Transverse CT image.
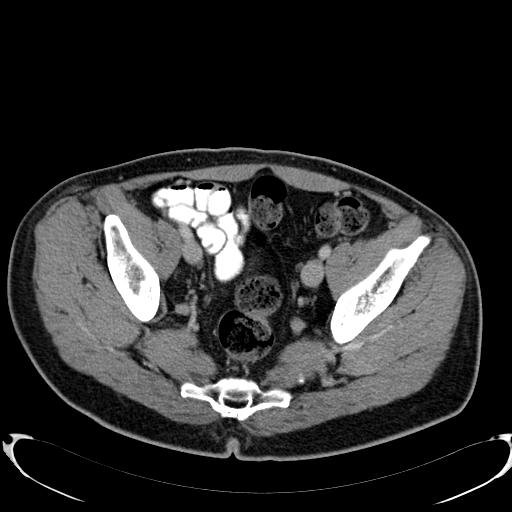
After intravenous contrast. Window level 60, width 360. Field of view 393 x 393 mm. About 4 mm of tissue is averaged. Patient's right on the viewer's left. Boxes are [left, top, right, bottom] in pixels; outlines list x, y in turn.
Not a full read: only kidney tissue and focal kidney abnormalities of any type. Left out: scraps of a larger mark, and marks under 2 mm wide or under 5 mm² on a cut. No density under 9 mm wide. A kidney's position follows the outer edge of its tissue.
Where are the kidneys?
This slice is roughly 12 cm below the level of the kidneys and shows no kidney.
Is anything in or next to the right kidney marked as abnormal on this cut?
No.
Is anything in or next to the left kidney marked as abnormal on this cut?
No.